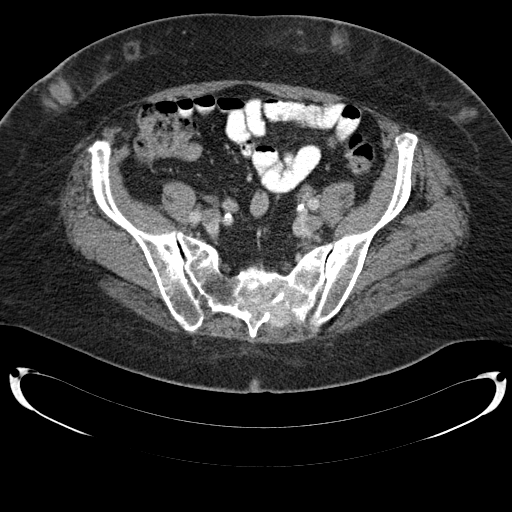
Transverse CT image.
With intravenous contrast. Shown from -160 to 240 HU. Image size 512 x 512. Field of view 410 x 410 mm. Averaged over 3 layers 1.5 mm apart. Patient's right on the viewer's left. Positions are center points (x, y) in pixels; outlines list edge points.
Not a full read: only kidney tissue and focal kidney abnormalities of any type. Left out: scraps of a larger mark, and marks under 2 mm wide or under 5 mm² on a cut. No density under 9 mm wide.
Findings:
No kidney is on this slice, which lies about 6 cm below the level of the kidney.